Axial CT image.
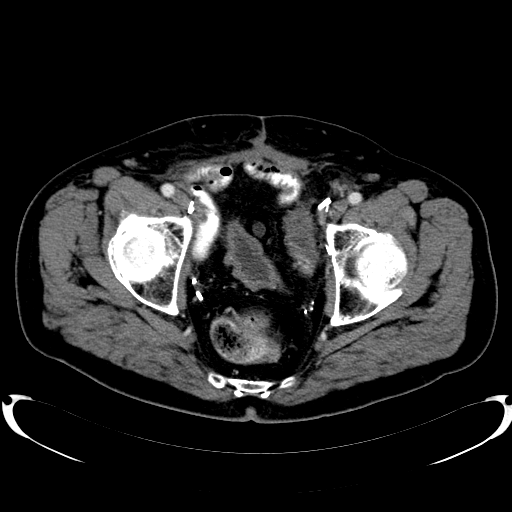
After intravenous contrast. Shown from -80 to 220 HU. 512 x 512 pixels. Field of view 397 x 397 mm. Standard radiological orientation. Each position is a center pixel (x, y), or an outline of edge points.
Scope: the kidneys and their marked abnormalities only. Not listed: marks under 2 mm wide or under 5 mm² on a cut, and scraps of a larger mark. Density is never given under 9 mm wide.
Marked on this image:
This slice is about 15 cm below the level of the kidneys and shows no kidney.